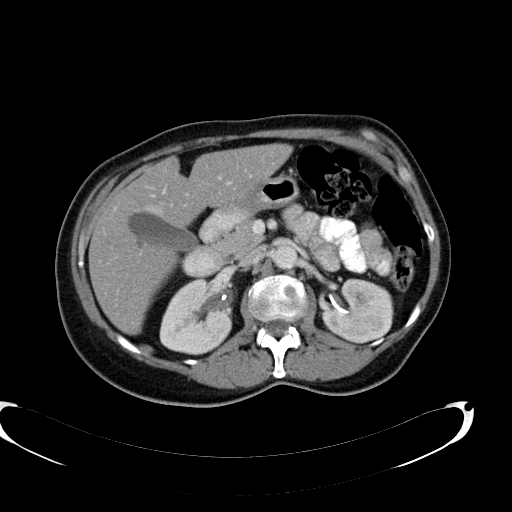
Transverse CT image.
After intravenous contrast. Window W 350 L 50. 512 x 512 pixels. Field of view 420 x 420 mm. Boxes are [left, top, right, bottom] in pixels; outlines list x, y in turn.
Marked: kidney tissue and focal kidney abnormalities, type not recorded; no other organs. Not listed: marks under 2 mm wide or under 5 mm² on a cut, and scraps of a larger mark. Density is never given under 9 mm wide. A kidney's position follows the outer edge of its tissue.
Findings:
Right kidney tissue: [158, 278, 234, 356], at the level of its interpolar region. Left kidney tissue: [320, 277, 396, 346], at the level of its interpolar region.
No focal lesion is recorded in either kidney on this cut.